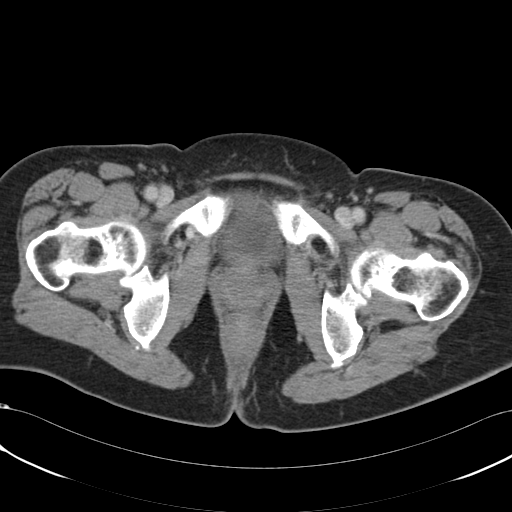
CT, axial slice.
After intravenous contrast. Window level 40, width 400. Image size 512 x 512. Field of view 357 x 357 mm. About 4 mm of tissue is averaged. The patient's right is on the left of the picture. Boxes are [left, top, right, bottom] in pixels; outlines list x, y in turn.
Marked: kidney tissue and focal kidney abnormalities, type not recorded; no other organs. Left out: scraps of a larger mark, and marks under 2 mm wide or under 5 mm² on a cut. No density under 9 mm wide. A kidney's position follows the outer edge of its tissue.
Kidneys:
The slice lies below the level of the kidneys, by roughly 15 cm; no kidney tissue is cut.